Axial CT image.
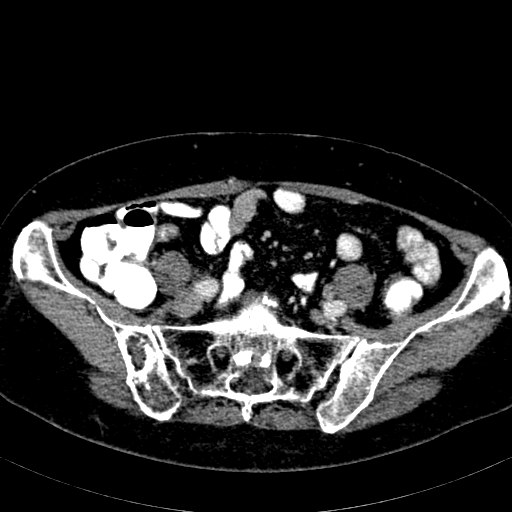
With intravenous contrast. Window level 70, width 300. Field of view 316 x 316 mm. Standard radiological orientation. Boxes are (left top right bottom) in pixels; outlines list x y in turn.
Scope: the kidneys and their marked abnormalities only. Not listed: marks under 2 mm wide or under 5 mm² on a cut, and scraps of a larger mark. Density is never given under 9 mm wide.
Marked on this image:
This slice is roughly 8 cm below the level of the kidneys and shows no kidney.